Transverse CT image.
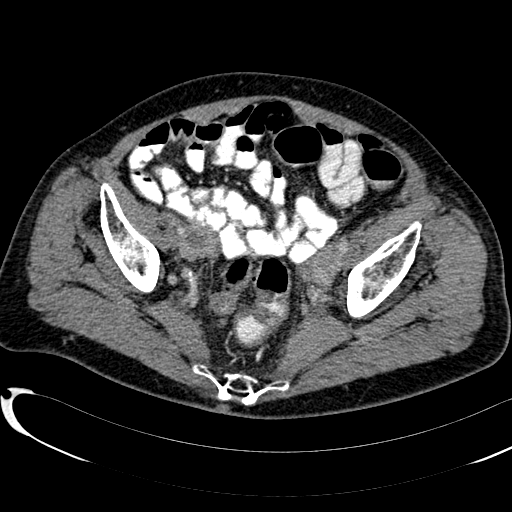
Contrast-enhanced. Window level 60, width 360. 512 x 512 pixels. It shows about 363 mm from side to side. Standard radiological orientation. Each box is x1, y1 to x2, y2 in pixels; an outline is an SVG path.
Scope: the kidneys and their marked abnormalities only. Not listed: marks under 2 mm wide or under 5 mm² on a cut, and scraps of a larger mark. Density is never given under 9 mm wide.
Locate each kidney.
This slice is roughly 8 cm below the level of the kidneys and shows no kidney.
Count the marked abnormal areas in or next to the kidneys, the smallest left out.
None.